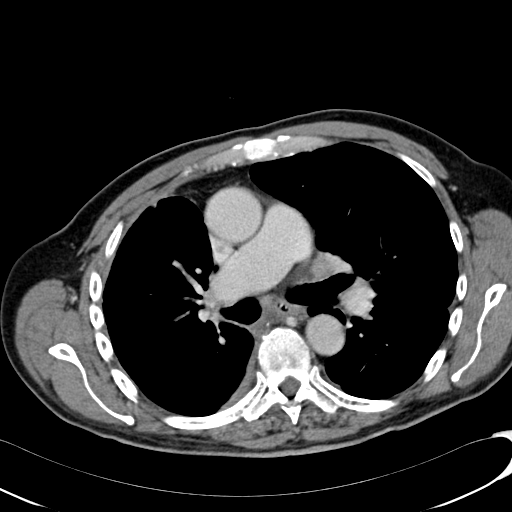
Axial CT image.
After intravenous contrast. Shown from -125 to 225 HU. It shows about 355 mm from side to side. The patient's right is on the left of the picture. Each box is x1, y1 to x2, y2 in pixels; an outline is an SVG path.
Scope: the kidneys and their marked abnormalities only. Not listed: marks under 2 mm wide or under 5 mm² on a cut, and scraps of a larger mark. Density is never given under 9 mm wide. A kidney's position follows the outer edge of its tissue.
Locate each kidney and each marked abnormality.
No kidney is on this slice, which lies roughly 15 cm above the level of the kidneys.